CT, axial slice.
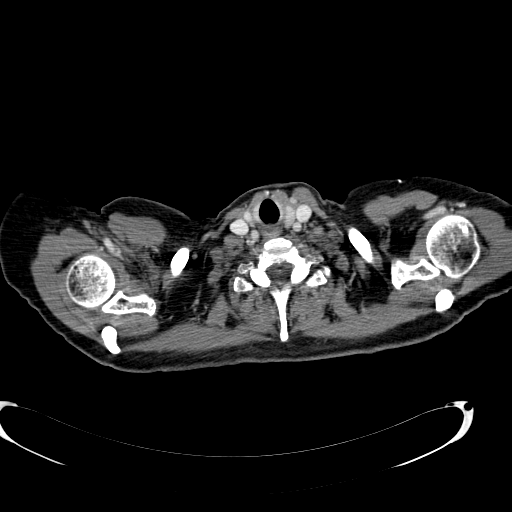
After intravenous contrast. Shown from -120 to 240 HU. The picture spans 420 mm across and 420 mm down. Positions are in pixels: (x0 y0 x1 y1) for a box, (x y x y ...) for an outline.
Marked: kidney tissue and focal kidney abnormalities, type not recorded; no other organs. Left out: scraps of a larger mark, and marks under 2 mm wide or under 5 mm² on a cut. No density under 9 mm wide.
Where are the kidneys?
This slice is about 26 cm above the level of the kidneys and shows no kidney.
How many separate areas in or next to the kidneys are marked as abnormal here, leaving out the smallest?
None.